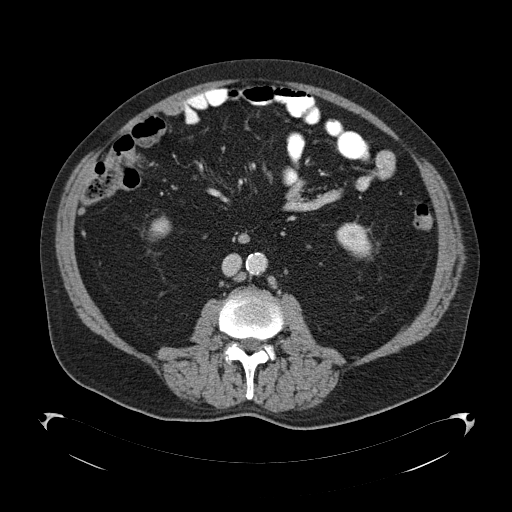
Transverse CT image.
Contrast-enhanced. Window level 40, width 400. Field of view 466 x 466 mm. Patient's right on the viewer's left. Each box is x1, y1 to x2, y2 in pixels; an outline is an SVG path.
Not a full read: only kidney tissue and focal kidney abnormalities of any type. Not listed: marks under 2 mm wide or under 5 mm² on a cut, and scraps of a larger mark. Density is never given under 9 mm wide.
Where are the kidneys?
Right kidney tissue: x1=150 y1=216 x2=172 y2=238. Left kidney tissue: x1=334 y1=223 x2=372 y2=259.
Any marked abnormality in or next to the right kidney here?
No. No abnormality is recorded in the right kidney on this cut.
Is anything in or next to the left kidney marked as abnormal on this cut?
No. No abnormality is recorded in the left kidney on this cut.